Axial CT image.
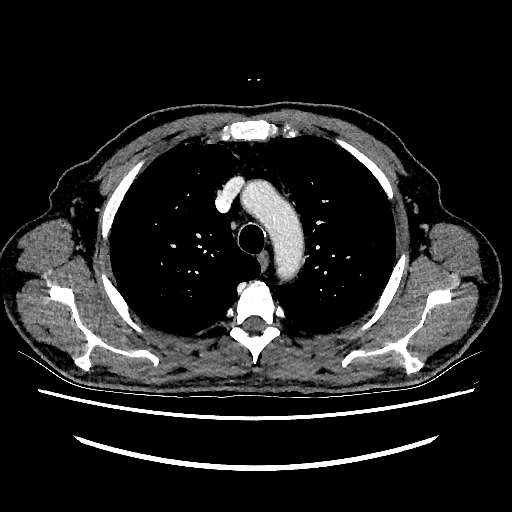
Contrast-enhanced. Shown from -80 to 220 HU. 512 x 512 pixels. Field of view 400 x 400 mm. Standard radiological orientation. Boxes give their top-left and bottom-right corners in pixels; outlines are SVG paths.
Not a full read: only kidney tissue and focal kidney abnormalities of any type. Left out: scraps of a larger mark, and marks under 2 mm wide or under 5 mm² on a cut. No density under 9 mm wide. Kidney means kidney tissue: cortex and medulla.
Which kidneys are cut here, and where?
This slice is about 18 cm above the level of the kidneys and shows no kidney.
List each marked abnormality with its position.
None.